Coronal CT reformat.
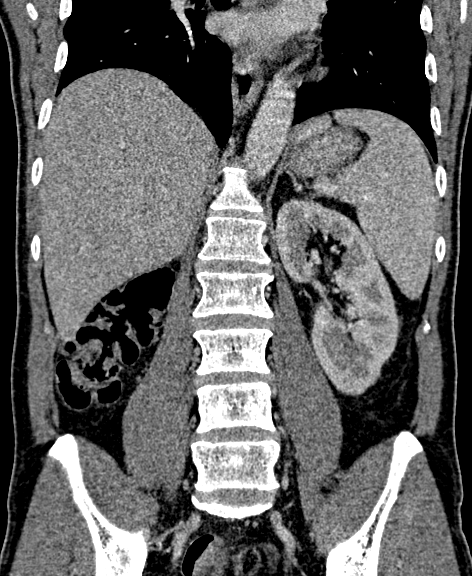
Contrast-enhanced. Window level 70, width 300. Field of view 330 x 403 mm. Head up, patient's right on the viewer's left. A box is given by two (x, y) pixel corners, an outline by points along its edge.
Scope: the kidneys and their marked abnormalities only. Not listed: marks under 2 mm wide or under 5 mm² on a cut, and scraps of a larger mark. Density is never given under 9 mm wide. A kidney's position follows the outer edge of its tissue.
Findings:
The right renal fossa holds no kidney. Left kidney tissue: outline (293, 198) (307, 199) (309, 201) (316, 202) (325, 208) (334, 209) (351, 219) (374, 251) (377, 263) (380, 266) (382, 273) (388, 282) (388, 286) (394, 299) (395, 308) (397, 310) (398, 318) (400, 320) (400, 332) (398, 334) (397, 345) (391, 358) (382, 369) (380, 377) (362, 395) (347, 395) (335, 388) (325, 374) (315, 352) (314, 344) (312, 342) (312, 325) (314, 323) (314, 314) (317, 310) (317, 307) (321, 304) (327, 304) (331, 306) (332, 316) (334, 318) (339, 319) (344, 325) (343, 329) (347, 330) (347, 336) (350, 339) (352, 337) (350, 323) (355, 322) (357, 320) (358, 312) (352, 304) (350, 297) (338, 287) (334, 277) (334, 273) (341, 267) (342, 258) (347, 250) (330, 235) (324, 235) (319, 230) (313, 230) (307, 242) (307, 250) (311, 253) (308, 260) (315, 265) (314, 277) (312, 279) (312, 282) (298, 284) (290, 278) (277, 252) (277, 215) (282, 205).
No focal abnormality is recorded in the left kidney on this cut.